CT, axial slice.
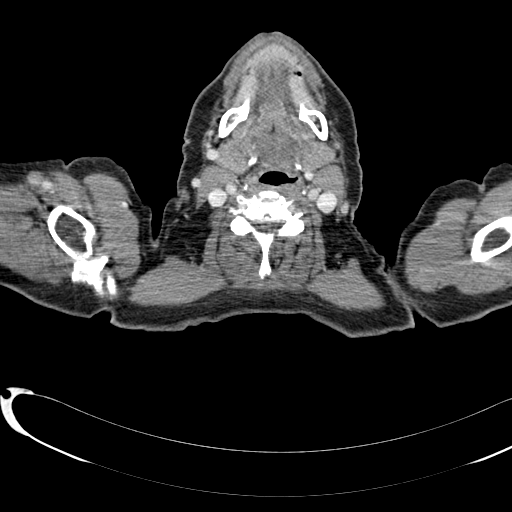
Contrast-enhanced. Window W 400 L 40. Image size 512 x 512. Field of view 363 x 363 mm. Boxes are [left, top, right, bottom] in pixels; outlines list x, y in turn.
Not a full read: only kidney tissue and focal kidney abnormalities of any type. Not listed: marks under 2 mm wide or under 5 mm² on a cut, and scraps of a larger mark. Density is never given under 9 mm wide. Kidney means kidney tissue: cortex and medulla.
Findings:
The slice lies above the level of the kidneys, by about 29 cm; no kidney tissue is cut.